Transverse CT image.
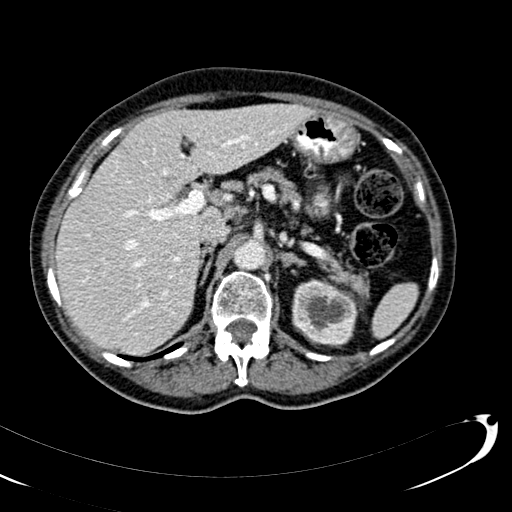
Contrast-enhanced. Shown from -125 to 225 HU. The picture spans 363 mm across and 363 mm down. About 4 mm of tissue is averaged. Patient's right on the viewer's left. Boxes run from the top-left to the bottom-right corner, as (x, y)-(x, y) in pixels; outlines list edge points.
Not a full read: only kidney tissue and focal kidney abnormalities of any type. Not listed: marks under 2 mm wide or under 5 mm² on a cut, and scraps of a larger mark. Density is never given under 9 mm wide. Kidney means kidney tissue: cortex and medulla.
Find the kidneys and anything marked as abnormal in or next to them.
The right kidney is not seen on this cut. Left kidney (290, 279)-(359, 346), cut through its upper pole.
No lesion is recorded in the left kidney on this cut.